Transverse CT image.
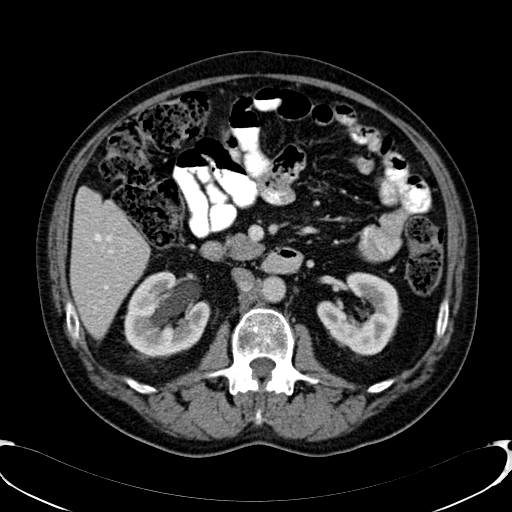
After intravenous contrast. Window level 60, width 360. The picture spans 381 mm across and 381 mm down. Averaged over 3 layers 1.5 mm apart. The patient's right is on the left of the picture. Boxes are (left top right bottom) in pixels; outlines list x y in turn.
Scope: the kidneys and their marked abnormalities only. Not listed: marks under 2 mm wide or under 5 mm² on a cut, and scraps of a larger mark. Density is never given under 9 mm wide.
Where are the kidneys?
Right kidney tissue: outline (163 271 167 271 168 273 175 275 176 281 172 289 160 295 159 300 157 301 157 308 155 313 152 315 153 323 157 327 160 327 162 329 175 328 179 321 183 319 188 310 192 306 198 304 199 302 206 302 208 307 210 308 210 318 208 319 206 328 204 329 199 340 191 347 186 348 183 351 172 353 169 356 146 356 144 353 137 351 132 345 128 343 128 340 126 339 125 335 125 317 126 313 128 312 130 298 132 297 133 293 136 291 138 286 146 278 150 277 153 274 162 273); the slice crosses its middle third. Left kidney tissue: outline (352 273 366 273 382 278 389 284 393 285 396 290 396 293 398 294 399 318 398 324 395 328 394 335 392 336 386 347 382 351 375 353 374 355 360 355 359 353 352 351 346 345 340 344 325 328 323 322 318 317 318 305 324 301 331 302 332 304 338 306 347 314 350 323 355 323 360 327 366 323 371 314 375 312 374 306 371 304 370 301 366 300 365 298 357 297 349 289 347 284 347 277 349 274), cut through its middle third.
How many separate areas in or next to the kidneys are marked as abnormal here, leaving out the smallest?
None.
No focal abnormality is marked in either kidney on this image.